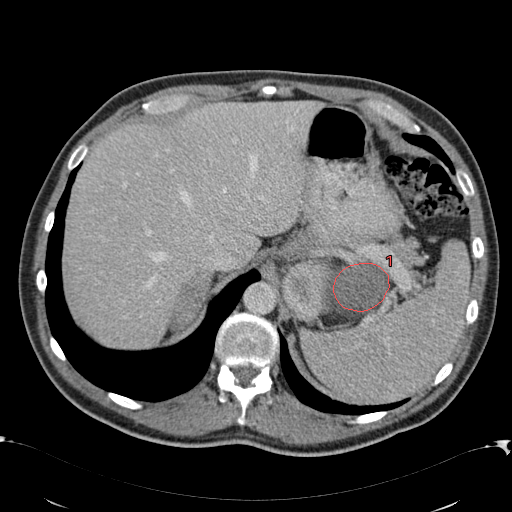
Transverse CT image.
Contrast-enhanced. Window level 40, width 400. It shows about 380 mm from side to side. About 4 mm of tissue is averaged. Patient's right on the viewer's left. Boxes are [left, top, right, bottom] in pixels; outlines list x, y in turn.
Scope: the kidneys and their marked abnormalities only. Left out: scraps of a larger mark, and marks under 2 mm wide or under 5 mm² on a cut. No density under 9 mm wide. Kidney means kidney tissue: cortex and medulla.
The right kidney is not seen on this cut. On the left, this cut meets only the focal lesion; it joins the kidney tissue on other slices.
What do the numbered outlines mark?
1. Focal lesion of the left kidney, 40 by 33 mm, about 30 HU inside.